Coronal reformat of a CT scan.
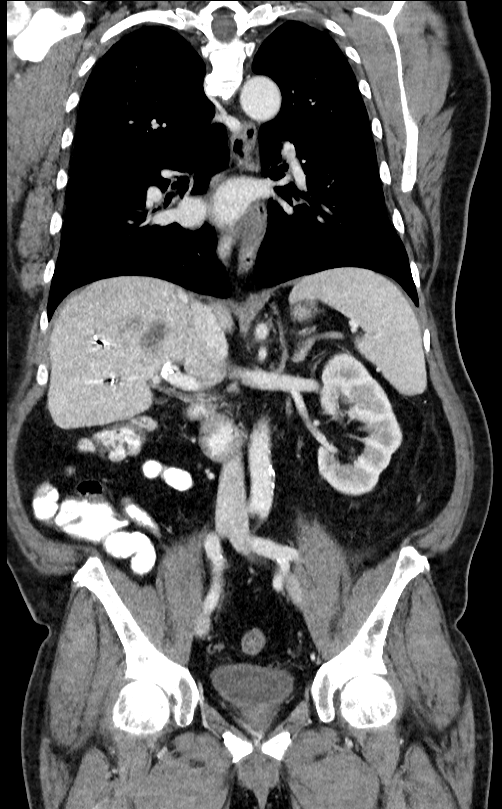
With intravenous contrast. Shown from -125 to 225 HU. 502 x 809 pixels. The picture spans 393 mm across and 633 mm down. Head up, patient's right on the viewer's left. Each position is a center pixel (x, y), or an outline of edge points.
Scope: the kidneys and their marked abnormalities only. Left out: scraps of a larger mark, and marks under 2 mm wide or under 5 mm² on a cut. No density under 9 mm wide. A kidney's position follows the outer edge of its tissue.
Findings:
The right kidney is not seen on this cut. Left kidney tissue: outline (337, 355) (348, 355) (354, 358) (380, 385) (386, 394) (386, 399) (390, 405) (392, 414) (398, 424) (400, 431) (399, 444) (391, 455) (388, 464) (384, 468) (370, 490) (361, 494) (346, 493) (336, 488) (325, 478) (318, 464) (318, 455) (320, 449) (322, 448) (328, 450) (338, 462) (353, 463) (363, 452) (365, 447) (365, 445) (360, 439) (368, 435) (368, 434) (363, 430) (363, 425) (360, 422) (352, 419) (346, 413) (349, 409) (349, 408) (343, 401) (343, 398) (342, 396) (338, 400) (335, 408) (338, 413) (336, 414) (329, 414) (322, 401) (322, 395) (325, 387) (325, 384) (323, 381) (324, 370) (331, 360).
No abnormality is recorded in the left kidney on this cut.